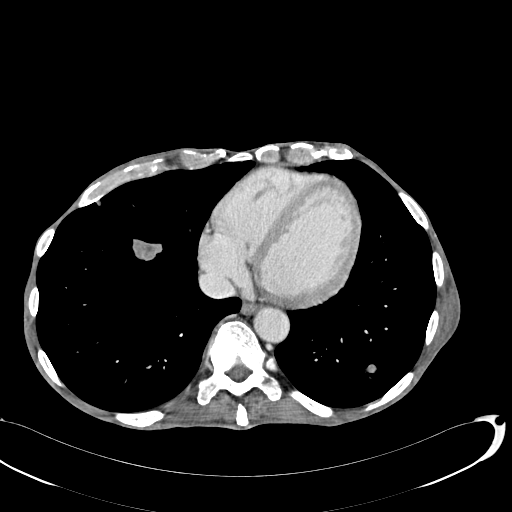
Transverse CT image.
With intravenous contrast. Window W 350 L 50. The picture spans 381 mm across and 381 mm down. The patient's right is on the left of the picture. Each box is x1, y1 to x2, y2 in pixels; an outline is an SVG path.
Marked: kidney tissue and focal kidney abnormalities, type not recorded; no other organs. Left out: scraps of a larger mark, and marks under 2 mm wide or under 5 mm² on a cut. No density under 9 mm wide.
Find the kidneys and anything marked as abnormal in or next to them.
No kidney is on this slice, which lies about 12 cm above the level of the kidney.